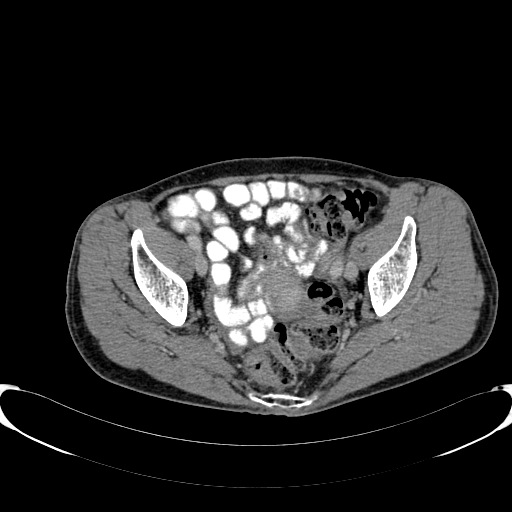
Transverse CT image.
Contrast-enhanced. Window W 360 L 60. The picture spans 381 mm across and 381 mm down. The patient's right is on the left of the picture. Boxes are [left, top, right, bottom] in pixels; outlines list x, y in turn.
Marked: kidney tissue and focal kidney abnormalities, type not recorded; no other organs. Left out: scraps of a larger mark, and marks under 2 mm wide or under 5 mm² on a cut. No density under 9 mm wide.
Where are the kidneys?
No kidney is on this slice, which lies roughly 9 cm below the level of the kidneys.
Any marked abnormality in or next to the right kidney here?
No.
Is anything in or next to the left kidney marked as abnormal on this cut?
No.